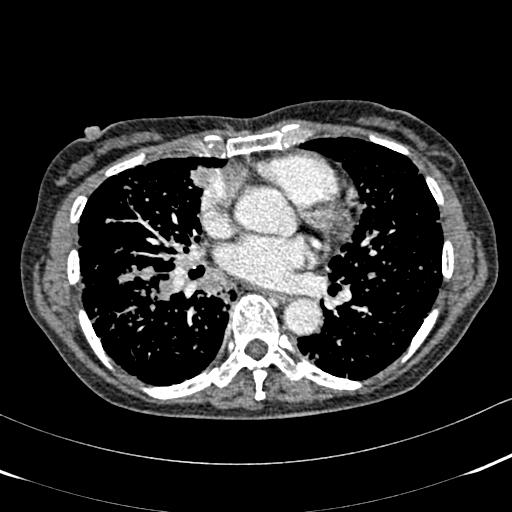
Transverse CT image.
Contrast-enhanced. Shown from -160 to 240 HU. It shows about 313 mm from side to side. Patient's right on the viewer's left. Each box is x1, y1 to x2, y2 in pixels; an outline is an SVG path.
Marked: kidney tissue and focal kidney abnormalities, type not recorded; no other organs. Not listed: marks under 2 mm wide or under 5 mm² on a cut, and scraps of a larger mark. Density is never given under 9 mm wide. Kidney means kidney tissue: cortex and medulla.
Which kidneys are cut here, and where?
This slice is about 9 cm above the level of the kidneys and shows no kidney.
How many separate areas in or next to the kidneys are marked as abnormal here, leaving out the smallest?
None.